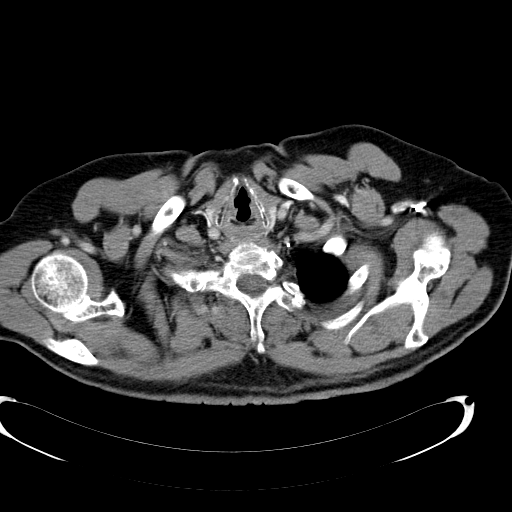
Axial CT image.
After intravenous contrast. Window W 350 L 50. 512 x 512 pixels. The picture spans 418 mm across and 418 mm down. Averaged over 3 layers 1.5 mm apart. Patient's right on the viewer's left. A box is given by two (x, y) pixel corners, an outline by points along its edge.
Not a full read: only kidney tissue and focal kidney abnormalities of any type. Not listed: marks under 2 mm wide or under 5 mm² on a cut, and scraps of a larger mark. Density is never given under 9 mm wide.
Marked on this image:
The slice lies above the level of the kidneys, by roughly 27 cm; no kidney tissue is cut.